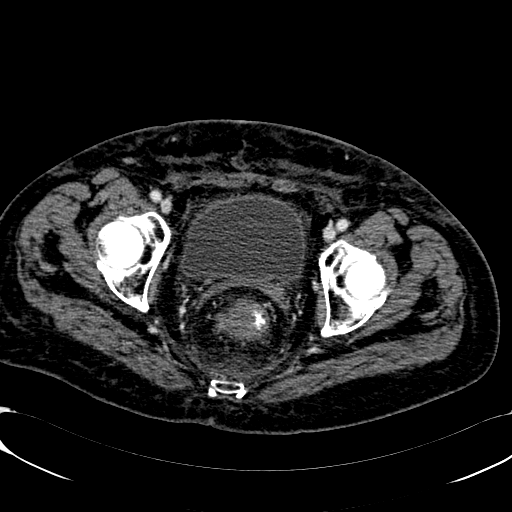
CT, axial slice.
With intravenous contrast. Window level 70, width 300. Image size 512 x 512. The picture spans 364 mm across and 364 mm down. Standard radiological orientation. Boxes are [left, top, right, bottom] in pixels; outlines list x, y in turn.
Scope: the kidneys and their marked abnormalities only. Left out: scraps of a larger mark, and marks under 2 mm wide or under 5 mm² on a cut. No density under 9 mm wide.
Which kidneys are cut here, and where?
This slice is about 14 cm below the level of the kidneys and shows no kidney.
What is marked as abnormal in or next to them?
None.